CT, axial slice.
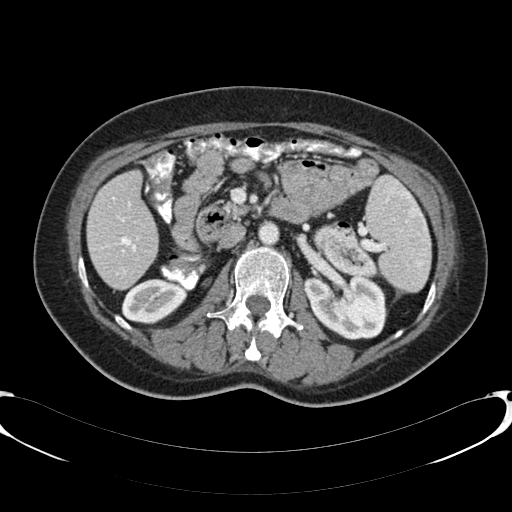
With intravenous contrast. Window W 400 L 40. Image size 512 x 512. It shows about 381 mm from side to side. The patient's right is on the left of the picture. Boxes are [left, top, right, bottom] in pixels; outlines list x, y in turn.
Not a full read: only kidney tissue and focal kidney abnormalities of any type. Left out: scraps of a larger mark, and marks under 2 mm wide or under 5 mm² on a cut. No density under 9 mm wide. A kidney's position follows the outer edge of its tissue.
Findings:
Right kidney tissue: [120, 277, 187, 325]; the slice crosses its lower pole. Left kidney tissue: [303, 275, 387, 341], at the level of its mid portion.
No focal abnormality is marked in either kidney on this image.